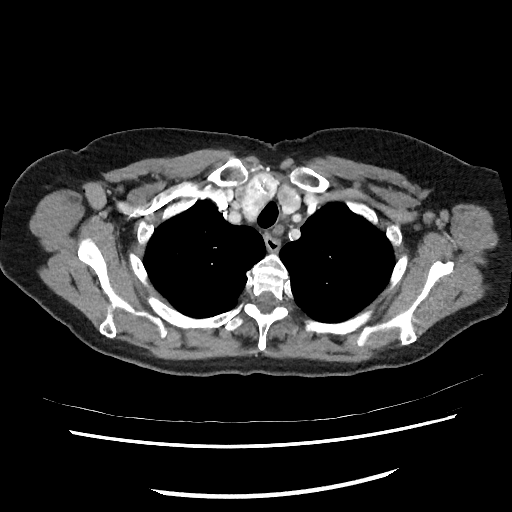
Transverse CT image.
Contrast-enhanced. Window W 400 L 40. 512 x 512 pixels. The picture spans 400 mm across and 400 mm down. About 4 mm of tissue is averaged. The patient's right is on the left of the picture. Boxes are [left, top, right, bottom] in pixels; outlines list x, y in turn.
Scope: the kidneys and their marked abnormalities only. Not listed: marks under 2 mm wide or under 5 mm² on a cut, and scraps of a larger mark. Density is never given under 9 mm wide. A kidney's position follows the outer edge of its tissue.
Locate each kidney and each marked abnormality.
This slice is about 21 cm above the level of the kidneys and shows no kidney.